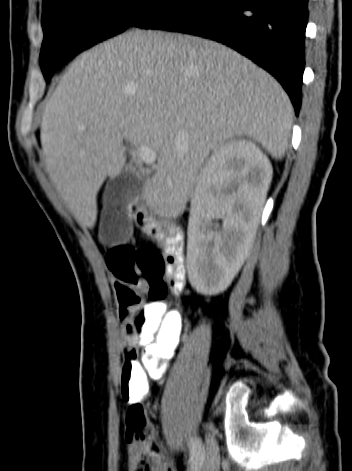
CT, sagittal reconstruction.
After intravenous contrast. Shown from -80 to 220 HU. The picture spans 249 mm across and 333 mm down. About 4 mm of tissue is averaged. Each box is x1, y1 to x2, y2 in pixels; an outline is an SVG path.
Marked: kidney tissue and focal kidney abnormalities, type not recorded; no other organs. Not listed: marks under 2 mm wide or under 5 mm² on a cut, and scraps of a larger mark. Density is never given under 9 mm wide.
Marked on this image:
Right kidney x1=185 y1=139 x2=275 y2=299.
No focal abnormality is marked in the right kidney on this image.